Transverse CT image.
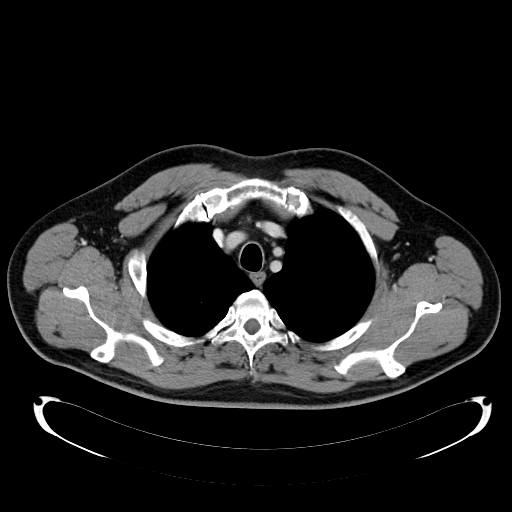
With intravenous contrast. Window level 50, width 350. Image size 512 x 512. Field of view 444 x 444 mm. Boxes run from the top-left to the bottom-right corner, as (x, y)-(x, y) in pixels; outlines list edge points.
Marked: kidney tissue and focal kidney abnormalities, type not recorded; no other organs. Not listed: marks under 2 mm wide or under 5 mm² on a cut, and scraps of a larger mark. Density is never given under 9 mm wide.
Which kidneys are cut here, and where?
No kidney is on this slice, which lies about 25 cm above the level of the kidneys.
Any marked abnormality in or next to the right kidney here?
No.
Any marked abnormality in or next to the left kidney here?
No.